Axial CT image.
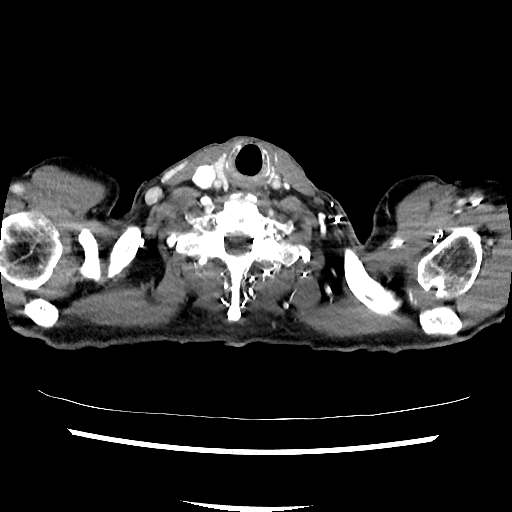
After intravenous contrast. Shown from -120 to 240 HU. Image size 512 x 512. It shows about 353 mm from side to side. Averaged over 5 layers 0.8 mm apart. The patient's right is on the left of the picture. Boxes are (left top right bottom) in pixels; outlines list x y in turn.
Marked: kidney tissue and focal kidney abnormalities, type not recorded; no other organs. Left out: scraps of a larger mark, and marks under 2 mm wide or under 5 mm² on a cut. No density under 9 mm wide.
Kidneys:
This slice is about 25 cm above the level of the kidneys and shows no kidney.